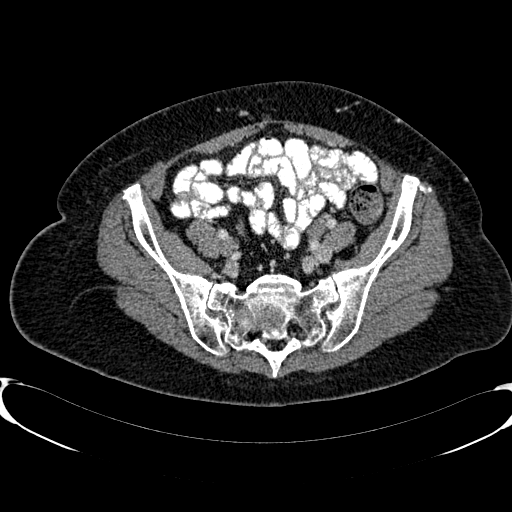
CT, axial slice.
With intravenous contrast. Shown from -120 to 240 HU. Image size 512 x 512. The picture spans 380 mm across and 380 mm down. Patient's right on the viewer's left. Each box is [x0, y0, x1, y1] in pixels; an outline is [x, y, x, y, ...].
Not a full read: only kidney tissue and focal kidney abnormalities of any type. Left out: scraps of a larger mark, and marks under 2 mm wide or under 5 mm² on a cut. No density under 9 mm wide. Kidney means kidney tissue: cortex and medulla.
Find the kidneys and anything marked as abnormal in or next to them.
The slice lies below the level of the kidneys, by roughly 9 cm; no kidney tissue is cut.